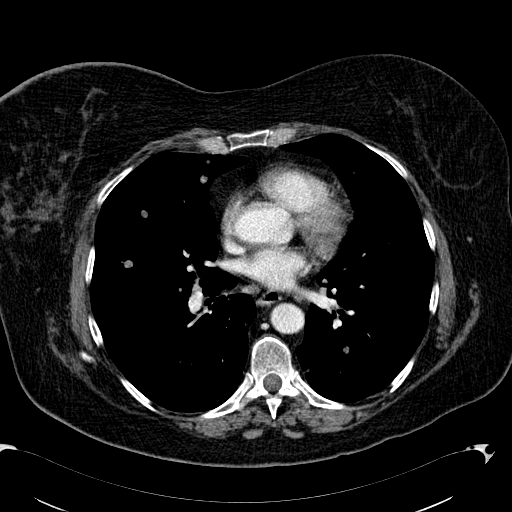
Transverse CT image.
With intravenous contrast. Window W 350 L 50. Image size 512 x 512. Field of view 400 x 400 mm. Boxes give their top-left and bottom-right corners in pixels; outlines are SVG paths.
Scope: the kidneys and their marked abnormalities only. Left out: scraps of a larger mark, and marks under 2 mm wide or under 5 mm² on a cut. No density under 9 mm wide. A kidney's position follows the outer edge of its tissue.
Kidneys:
This slice is about 9 cm above the level of the kidneys and shows no kidney.